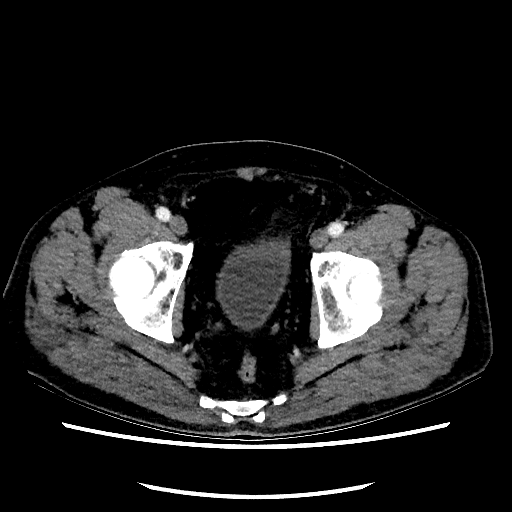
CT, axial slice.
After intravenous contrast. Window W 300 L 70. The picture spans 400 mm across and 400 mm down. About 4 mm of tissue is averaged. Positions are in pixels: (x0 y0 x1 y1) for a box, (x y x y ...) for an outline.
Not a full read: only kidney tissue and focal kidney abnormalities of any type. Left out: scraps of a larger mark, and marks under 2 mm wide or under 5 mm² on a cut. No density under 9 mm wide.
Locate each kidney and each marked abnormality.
The slice lies below the level of the kidneys, by about 16 cm; no kidney tissue is cut.